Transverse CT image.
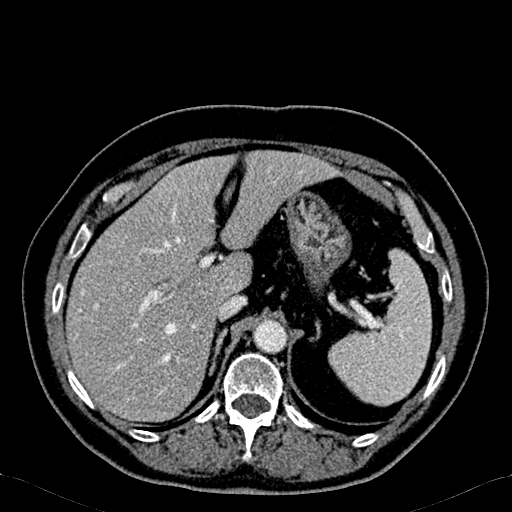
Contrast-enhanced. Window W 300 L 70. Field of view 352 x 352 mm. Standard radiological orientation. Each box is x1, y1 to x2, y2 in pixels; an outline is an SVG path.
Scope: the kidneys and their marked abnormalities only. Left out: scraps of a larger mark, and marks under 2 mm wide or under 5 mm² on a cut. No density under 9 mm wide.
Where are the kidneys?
The slice lies above the level of the kidney, by less than 3 cm; no kidney tissue is cut.
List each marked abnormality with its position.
None.